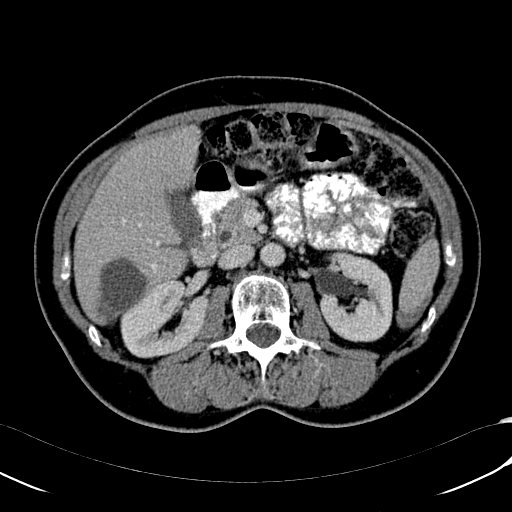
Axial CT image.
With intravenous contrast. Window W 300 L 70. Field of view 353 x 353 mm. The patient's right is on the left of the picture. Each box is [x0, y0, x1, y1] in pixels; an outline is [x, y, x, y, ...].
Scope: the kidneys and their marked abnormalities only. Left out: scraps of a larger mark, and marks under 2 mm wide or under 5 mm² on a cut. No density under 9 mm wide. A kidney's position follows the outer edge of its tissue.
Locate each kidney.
The right renal parenchyma is at [120, 279, 209, 360], cut through its middle third. Left kidney [319, 252, 394, 343], cut through its middle third.
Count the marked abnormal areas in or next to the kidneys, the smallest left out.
None.
No focal abnormality is marked in either kidney on this image.